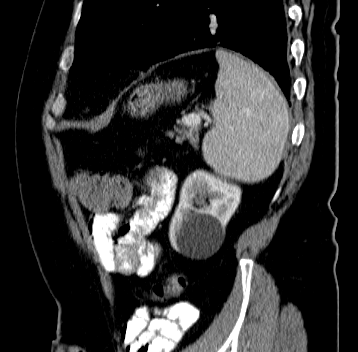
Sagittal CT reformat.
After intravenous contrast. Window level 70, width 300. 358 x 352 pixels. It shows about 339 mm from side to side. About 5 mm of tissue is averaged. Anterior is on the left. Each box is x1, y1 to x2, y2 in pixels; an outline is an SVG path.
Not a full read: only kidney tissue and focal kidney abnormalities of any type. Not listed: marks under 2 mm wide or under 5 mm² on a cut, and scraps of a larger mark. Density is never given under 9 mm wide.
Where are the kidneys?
Left kidney tissue: outline M198 169L206 170L220 179L240 186L242 191L241 202L229 221L226 229L223 228L221 223L211 215L204 213H196L190 215L179 231L176 238V243L178 249L175 250L170 241V223L179 201L183 183L190 173Z.
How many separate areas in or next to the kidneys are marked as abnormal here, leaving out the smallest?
One.
48 x 44 mm lesion of the left kidney, lower pole, outline M195 213H205L212 215L221 222L225 230L224 238L219 250L206 260H192L190 258L183 256L179 252L176 244V237L179 230L186 221L187 217Z; about 10 HU inside, close to water in density, lower than the kidney tissue beside it (about 105 HU).